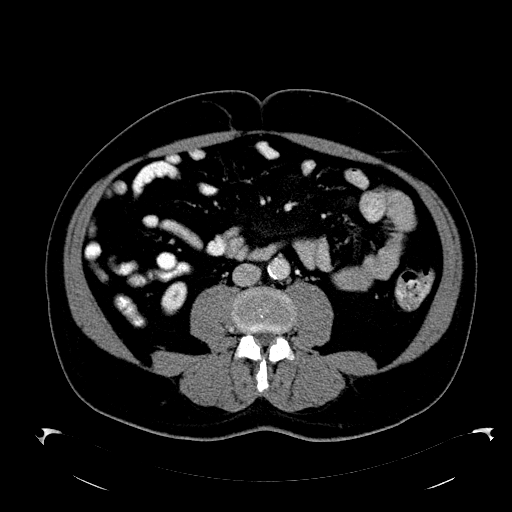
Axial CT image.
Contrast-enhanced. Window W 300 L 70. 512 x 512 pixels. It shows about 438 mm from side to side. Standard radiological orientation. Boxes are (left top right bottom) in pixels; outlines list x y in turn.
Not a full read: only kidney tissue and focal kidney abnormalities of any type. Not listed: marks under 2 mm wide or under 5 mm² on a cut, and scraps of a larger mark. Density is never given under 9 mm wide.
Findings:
Right kidney (160 281 189 313), cut through its lower pole. This cut lies at the very end of the left kidney.
No focal abnormality is marked in the right kidney on this image.